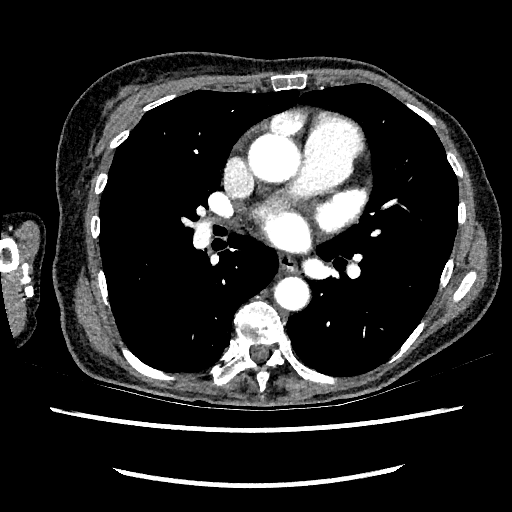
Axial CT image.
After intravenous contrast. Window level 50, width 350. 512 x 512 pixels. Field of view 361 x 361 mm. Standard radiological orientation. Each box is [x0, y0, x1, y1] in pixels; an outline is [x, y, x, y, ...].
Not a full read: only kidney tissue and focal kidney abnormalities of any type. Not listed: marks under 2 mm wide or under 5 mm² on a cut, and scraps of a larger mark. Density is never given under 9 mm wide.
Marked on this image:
No kidney is on this slice, which lies about 9 cm above the level of the kidneys.